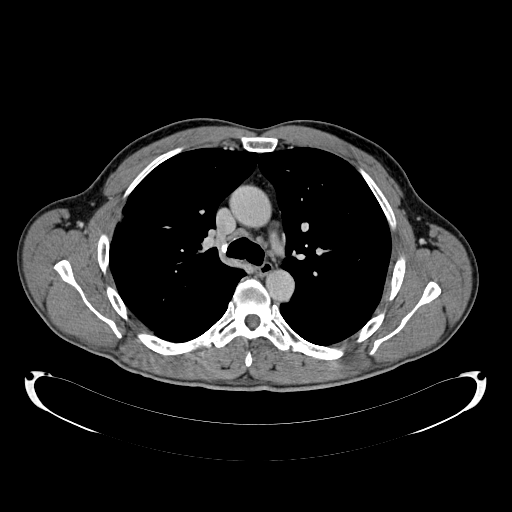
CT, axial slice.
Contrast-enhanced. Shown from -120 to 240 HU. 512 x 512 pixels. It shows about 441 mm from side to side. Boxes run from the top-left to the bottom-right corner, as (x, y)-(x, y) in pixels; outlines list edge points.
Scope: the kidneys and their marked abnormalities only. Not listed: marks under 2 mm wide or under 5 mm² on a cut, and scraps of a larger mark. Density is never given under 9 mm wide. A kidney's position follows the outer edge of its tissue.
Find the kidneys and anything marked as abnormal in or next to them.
This slice is about 19 cm above the level of the kidneys and shows no kidney.